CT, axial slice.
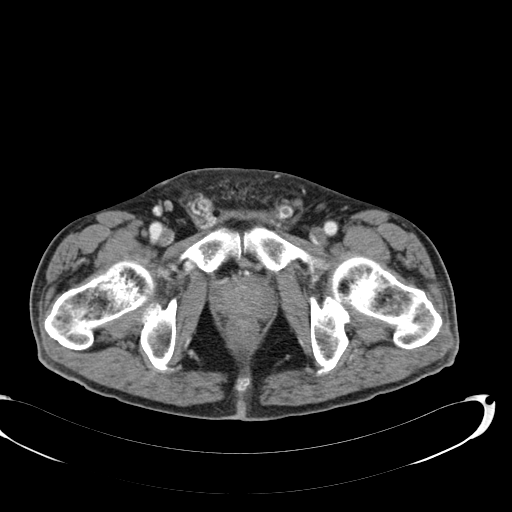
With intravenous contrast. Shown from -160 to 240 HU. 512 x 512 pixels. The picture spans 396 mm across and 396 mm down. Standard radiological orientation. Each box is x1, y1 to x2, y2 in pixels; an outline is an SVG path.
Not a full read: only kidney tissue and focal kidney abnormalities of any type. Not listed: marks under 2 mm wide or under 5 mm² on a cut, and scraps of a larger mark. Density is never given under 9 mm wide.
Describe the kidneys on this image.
This slice is roughly 18 cm below the level of the kidney and shows no kidney.